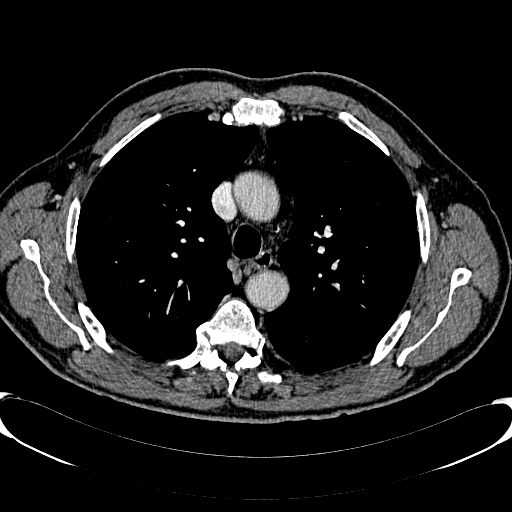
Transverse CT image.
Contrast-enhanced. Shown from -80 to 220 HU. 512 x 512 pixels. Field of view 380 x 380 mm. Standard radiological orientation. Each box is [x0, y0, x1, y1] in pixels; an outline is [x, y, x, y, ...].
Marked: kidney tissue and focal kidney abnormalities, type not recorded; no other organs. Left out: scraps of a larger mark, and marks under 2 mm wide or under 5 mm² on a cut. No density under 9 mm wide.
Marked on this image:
No kidney is on this slice, which lies about 19 cm above the level of the kidneys.